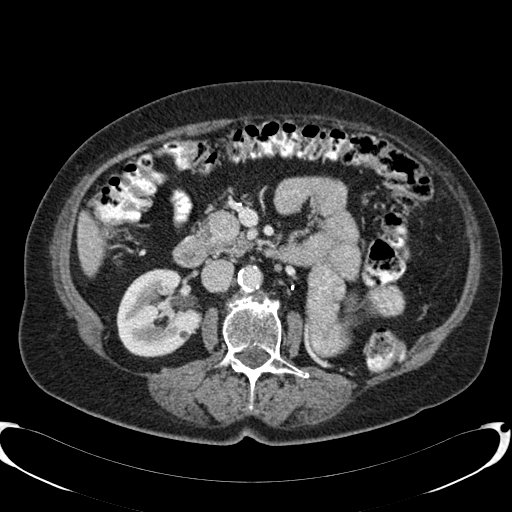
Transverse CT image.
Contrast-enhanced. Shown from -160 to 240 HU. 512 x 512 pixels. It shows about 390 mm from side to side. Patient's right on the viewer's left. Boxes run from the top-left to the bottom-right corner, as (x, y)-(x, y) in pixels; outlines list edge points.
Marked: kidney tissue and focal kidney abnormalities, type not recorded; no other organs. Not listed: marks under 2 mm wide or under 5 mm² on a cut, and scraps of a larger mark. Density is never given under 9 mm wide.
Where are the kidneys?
Right kidney tissue: outline (158, 269) (172, 270) (173, 272) (176, 272) (180, 276) (180, 284) (176, 285) (176, 289) (173, 291) (172, 294) (157, 293) (155, 295) (154, 301) (151, 304) (158, 309) (159, 316) (155, 320) (154, 325) (156, 327) (163, 327) (167, 323) (169, 315) (175, 315) (179, 314) (180, 312) (185, 312) (189, 310) (196, 310) (200, 312) (201, 319) (200, 323) (198, 324) (194, 332) (190, 334) (184, 331) (180, 333) (180, 336) (186, 339) (185, 343) (175, 351) (171, 353) (160, 354) (159, 356) (139, 356) (138, 354) (129, 351) (123, 344) (121, 337) (119, 336) (119, 306) (121, 305) (123, 295) (126, 293) (127, 289) (139, 277) (141, 277) (143, 274) (151, 272) (152, 270), cut through its interpolar region. There is no left kidney.
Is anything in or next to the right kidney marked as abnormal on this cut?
Yes. 6 x 6 mm focal abnormality of the right kidney, posteromedial part, at (179, 330)-(189, 339).
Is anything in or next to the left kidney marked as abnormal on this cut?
No.